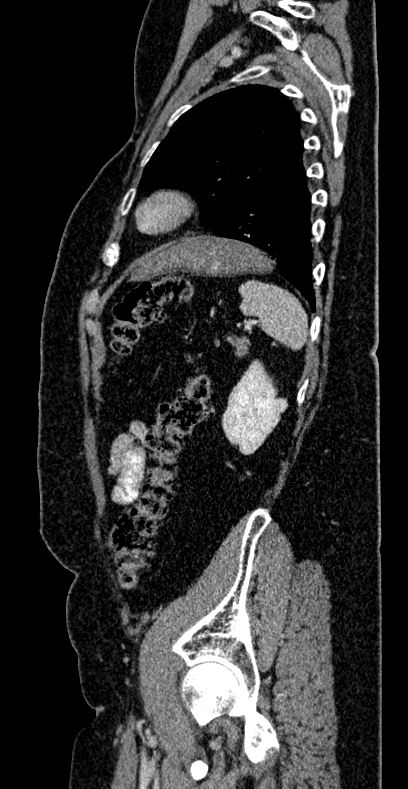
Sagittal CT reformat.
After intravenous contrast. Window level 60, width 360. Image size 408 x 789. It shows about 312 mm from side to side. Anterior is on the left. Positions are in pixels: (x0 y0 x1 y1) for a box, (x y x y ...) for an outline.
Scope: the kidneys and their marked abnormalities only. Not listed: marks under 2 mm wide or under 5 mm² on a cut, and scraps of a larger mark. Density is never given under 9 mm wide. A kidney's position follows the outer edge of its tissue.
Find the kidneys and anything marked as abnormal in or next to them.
Left kidney tissue: (220 361 287 456).
No focal abnormality is marked in the left kidney on this image.